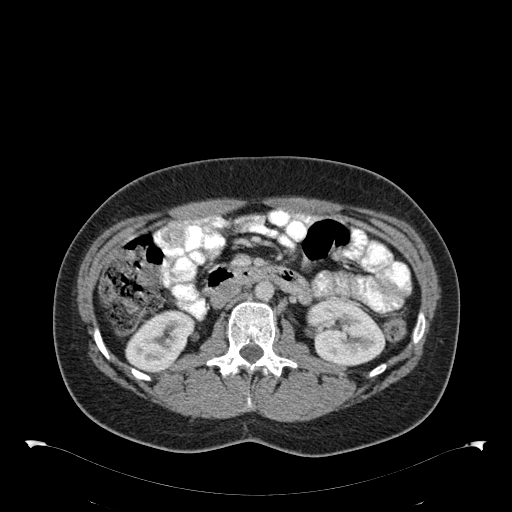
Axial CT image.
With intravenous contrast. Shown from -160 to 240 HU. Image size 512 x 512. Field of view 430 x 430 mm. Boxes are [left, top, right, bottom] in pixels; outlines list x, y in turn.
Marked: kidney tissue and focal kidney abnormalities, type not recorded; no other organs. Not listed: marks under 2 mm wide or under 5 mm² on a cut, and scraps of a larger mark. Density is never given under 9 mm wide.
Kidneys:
Right kidney [124, 309, 196, 375], at the level of its lower pole. The left renal parenchyma is at [305, 298, 387, 369]; the slice crosses its mid portion.
No focal abnormality is recorded in either kidney on this cut.